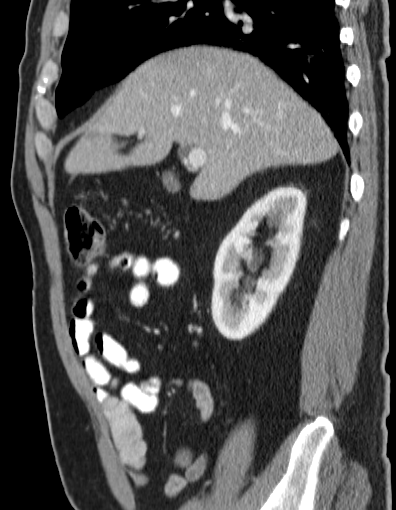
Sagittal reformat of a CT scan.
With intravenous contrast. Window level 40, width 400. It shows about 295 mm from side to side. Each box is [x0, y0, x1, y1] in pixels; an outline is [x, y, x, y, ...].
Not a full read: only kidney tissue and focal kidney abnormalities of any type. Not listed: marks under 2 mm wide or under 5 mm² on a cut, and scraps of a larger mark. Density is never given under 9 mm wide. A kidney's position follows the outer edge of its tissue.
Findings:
Right kidney tissue: outline [281, 187, 294, 187, 305, 194, 305, 215, 302, 227, 299, 252, 297, 261, 294, 266, 294, 270, 290, 280, 283, 292, 279, 296, 271, 312, 258, 329, 240, 341, 228, 340, 219, 332, 213, 320, 211, 312, 212, 292, 214, 286, 214, 264, 216, 256, 225, 238, 240, 221, 247, 210, 256, 202, 265, 197, 267, 194].